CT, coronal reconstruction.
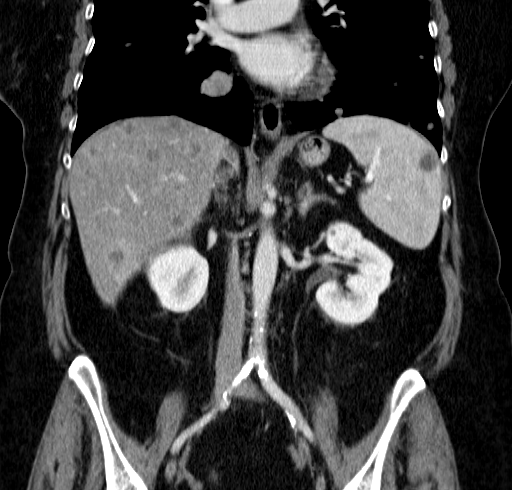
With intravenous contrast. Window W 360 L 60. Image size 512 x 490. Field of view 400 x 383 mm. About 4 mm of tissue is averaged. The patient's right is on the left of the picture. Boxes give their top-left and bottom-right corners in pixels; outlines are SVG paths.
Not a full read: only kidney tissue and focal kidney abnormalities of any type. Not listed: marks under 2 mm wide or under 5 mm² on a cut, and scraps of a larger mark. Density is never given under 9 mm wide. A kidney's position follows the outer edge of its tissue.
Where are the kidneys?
Right kidney x1=147 y1=246 x2=211 y2=315. Left kidney x1=314 y1=222 x2=394 y2=328.
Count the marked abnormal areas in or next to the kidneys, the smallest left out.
One.
- Left renal lesion, at x1=330 y1=231 x2=336 y2=237; under 5 mm on this cut.
No lesion is recorded in the right kidney on this cut.